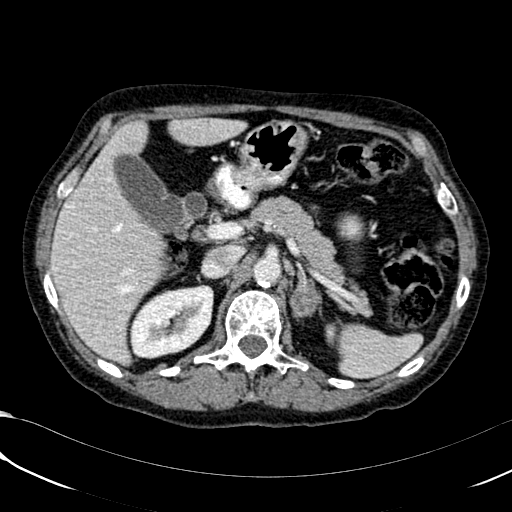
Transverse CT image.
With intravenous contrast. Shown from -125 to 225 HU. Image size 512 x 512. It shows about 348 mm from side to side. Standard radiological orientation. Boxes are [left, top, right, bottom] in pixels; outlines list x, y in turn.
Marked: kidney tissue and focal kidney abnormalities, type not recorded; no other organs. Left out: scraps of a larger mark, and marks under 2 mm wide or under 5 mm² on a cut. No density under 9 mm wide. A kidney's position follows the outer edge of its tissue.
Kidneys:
Right kidney [129, 284, 215, 360], cut through its upper pole. Left kidney tissue: [324, 321, 339, 348].
No lesion is recorded in either kidney on this cut.